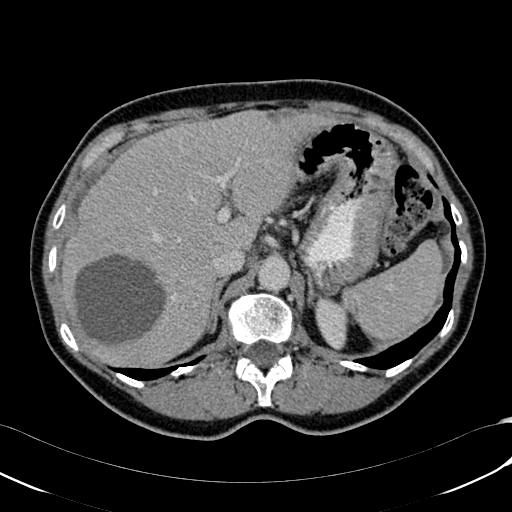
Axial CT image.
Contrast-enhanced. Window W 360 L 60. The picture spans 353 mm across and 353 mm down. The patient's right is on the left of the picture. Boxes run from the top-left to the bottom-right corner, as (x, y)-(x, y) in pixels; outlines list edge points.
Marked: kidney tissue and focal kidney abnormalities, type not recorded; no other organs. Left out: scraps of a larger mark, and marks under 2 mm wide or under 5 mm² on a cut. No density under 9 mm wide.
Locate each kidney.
The right kidney is not seen on this cut. The left renal parenchyma is at (314, 299)-(348, 352), cut through its upper third.
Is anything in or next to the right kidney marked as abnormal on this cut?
No.
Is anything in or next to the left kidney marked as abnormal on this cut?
None to list on this cut.